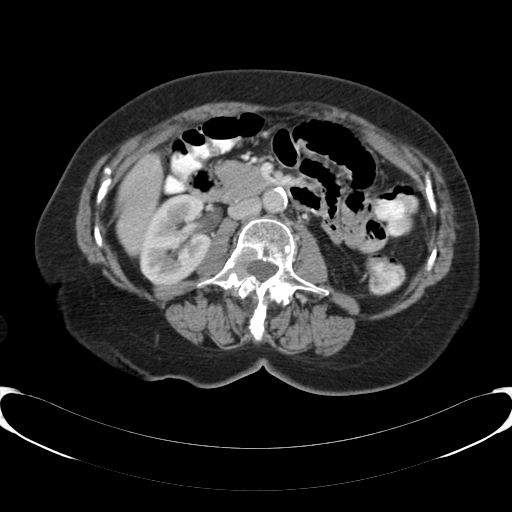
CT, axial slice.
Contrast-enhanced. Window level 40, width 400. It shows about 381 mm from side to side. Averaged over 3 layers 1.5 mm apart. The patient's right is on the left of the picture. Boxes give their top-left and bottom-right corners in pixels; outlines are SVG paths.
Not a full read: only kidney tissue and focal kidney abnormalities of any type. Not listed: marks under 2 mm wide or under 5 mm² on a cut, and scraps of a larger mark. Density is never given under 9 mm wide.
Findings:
Right kidney x1=139 y1=193 x2=212 y2=286. The left kidney ends at about this level.
No abnormality is recorded in the right kidney on this cut.